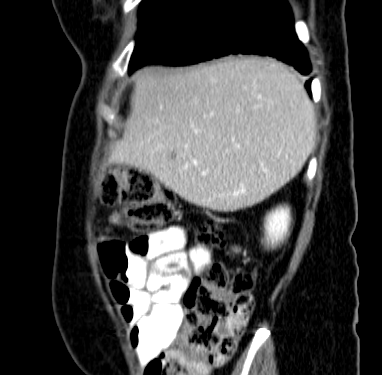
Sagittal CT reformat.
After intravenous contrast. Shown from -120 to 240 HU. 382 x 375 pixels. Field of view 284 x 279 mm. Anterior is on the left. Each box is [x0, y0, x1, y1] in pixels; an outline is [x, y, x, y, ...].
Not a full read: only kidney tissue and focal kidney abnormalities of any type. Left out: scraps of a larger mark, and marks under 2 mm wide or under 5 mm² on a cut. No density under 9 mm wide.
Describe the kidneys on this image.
Right kidney [262, 206, 293, 248].
The right kidney shows no marked focal lesion here.